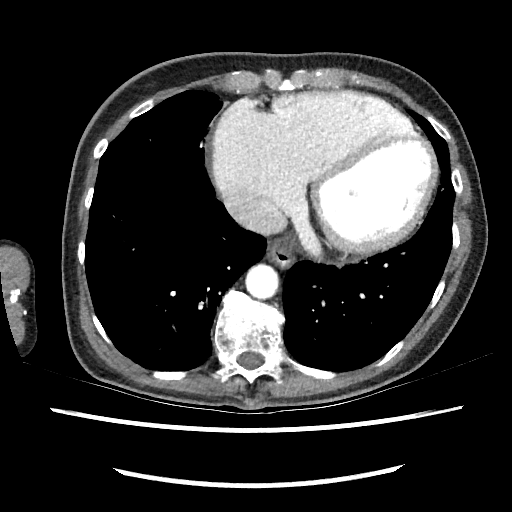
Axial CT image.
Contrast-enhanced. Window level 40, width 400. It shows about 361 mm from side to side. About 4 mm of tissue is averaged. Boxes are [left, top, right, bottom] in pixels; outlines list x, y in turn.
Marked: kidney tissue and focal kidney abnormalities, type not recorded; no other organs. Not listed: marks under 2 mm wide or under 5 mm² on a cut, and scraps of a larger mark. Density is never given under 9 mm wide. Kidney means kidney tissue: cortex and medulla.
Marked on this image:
The slice lies above the level of the kidneys, by less than 3 cm; no kidney tissue is cut.